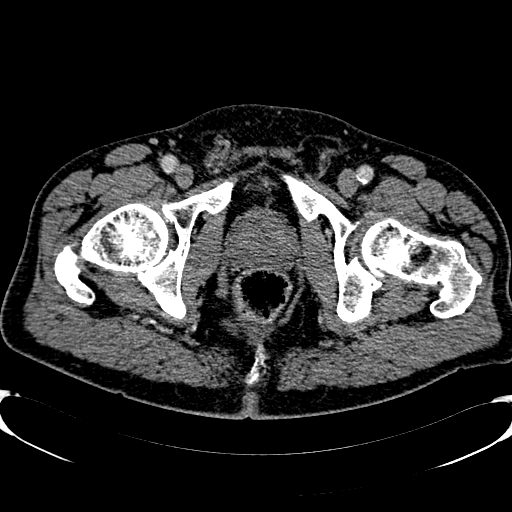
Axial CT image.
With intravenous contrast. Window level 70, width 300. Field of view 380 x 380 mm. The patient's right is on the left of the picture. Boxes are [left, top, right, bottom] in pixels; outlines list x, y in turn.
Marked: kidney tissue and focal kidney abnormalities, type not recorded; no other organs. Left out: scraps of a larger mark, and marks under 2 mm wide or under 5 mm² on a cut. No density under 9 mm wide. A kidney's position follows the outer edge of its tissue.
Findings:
No kidney is on this slice, which lies roughly 18 cm below the level of the kidneys.